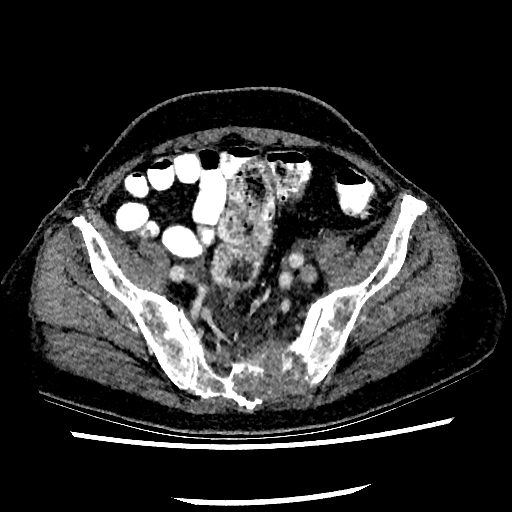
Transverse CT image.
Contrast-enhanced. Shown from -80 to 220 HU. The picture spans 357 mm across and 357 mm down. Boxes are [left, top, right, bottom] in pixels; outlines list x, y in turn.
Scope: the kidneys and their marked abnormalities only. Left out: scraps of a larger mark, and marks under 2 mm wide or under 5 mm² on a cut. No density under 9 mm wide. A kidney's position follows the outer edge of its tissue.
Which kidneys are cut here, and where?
No kidney is on this slice, which lies about 5 cm below the level of the kidneys.
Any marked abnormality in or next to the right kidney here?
No.
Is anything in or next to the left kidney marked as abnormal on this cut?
No.